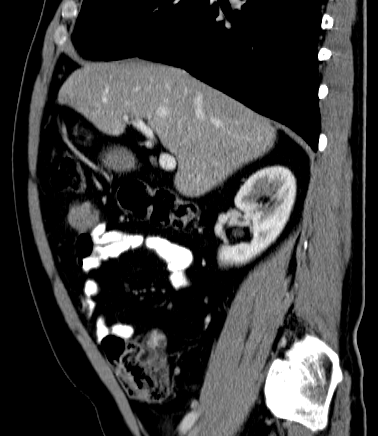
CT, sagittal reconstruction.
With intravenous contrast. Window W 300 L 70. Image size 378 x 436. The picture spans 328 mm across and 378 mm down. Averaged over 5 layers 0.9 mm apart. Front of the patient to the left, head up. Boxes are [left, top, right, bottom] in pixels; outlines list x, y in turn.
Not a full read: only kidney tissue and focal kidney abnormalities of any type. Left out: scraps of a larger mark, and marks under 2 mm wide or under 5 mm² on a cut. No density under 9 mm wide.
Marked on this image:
Right kidney [216, 164, 298, 268].
The right kidney shows no marked focal lesion here.